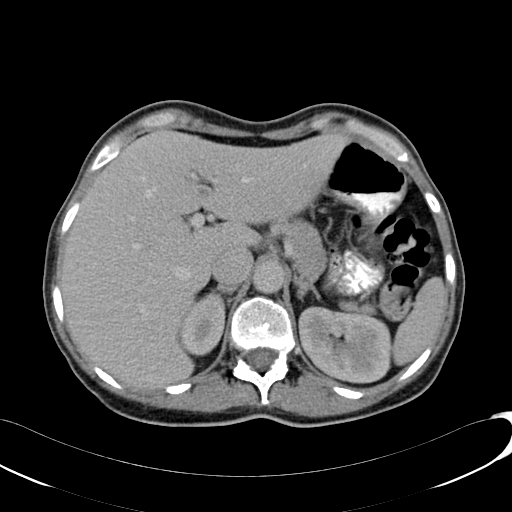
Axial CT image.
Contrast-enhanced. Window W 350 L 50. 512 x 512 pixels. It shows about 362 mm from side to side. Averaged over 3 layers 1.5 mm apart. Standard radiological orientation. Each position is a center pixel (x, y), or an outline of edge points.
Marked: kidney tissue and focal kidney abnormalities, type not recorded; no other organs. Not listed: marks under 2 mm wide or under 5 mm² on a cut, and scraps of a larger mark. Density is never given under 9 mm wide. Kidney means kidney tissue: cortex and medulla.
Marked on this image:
Right kidney tissue: outline (208, 294) (214, 294) (215, 296) (221, 298) (225, 310) (225, 325) (223, 328) (223, 333) (217, 345) (206, 354) (197, 355) (185, 347) (184, 340) (182, 339) (182, 328) (184, 327) (185, 318) (187, 317) (188, 313) (190, 312) (194, 304) (197, 303) (201, 298) (207, 296), cut through its upper third. Left kidney tissue: outline (311, 307) (327, 308) (328, 310) (334, 311) (335, 313) (369, 315) (370, 317) (376, 318) (377, 320) (383, 322) (388, 328) (390, 337) (390, 363) (388, 372) (382, 378) (376, 380) (375, 382) (370, 382) (367, 384) (357, 384) (353, 382) (348, 382) (346, 380) (334, 378) (333, 376) (330, 376) (327, 373) (322, 372) (319, 368) (317, 368) (314, 365) (314, 363) (308, 358) (306, 352) (304, 351) (303, 345) (301, 345) (301, 338) (298, 328) (298, 318) (300, 317) (301, 313) (305, 311) (307, 308).
No focal abnormality is marked in either kidney on this image.